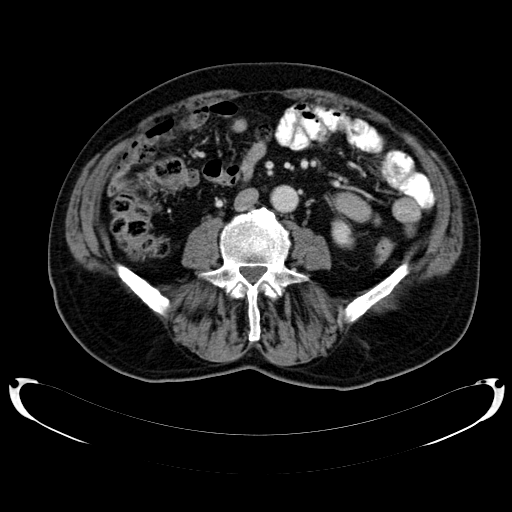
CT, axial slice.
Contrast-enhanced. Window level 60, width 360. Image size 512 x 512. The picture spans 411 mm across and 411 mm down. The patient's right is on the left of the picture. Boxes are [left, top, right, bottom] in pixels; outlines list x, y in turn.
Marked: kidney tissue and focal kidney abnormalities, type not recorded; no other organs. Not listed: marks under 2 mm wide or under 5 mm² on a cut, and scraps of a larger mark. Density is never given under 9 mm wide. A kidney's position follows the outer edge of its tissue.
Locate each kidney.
No right kidney on this image. Left kidney tissue: [329, 219, 355, 249], cut through its lower third.
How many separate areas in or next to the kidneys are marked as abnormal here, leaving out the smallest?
None.
No abnormality is recorded in the left kidney on this cut.